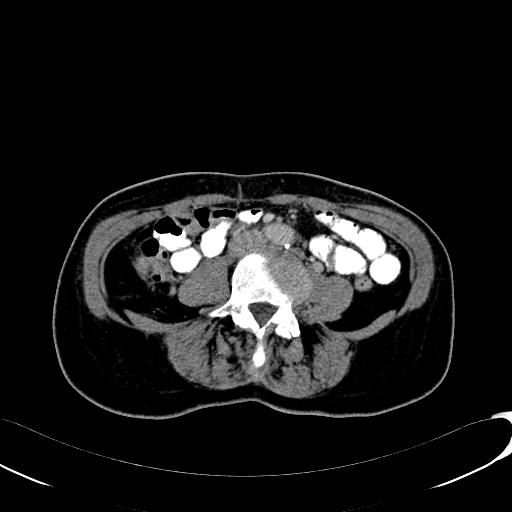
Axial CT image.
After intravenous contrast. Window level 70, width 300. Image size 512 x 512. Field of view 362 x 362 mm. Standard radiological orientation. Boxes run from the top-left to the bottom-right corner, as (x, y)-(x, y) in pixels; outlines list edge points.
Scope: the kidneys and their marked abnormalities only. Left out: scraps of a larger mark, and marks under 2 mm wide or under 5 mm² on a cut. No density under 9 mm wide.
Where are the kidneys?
This slice is about 3 cm below the level of the kidneys and shows no kidney.
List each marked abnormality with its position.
None.